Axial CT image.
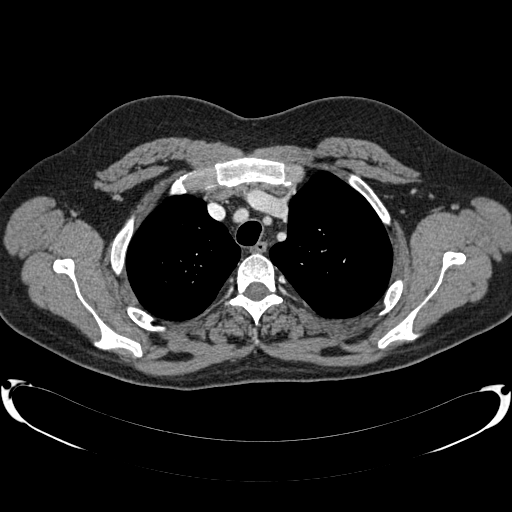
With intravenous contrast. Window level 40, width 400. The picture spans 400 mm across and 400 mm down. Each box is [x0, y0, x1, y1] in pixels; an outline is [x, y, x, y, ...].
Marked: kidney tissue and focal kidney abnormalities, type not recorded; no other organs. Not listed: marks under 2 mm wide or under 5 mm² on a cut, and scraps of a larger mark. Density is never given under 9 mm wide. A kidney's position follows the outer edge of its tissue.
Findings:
No kidney is on this slice, which lies roughly 24 cm above the level of the kidneys.